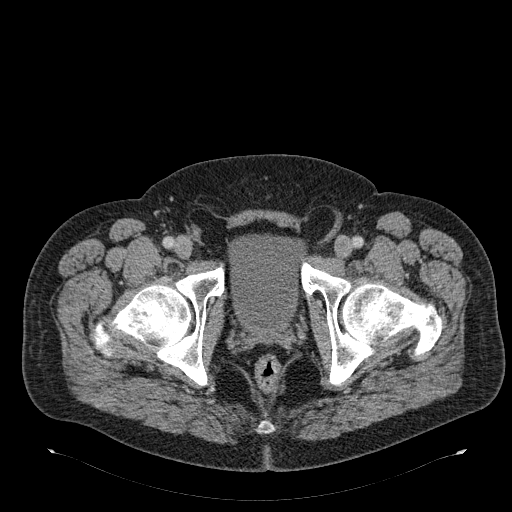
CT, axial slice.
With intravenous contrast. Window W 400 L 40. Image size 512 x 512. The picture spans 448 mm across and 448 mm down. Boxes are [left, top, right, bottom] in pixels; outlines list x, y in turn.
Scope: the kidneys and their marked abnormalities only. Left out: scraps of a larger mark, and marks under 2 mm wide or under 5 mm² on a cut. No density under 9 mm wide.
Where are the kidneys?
The slice lies below the level of the kidneys, by about 22 cm; no kidney tissue is cut.
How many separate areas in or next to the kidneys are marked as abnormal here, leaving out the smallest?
None.